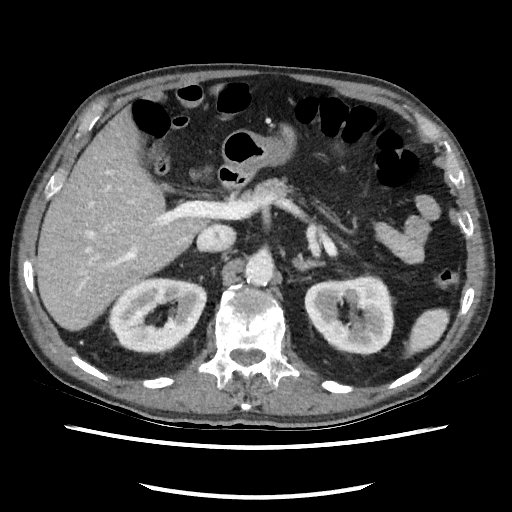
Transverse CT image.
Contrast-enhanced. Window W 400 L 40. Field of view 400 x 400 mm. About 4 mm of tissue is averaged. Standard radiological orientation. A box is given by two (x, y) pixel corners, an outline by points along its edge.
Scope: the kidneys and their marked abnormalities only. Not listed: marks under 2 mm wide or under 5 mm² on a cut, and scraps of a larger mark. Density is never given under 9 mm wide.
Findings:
Right kidney tissue: (108, 276)-(208, 354). The left renal parenchyma is at (303, 274)-(396, 357).
No focal abnormality is recorded in the right kidney on this cut.